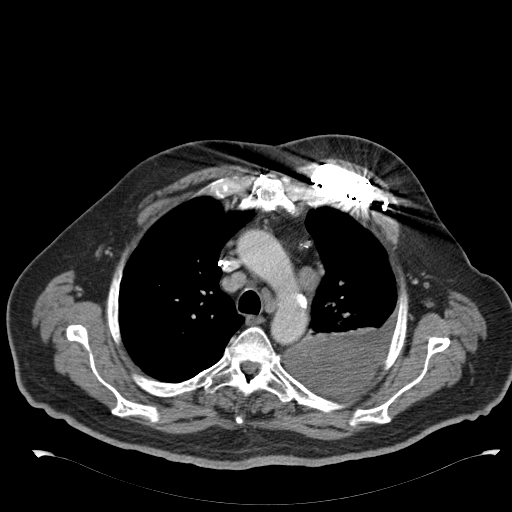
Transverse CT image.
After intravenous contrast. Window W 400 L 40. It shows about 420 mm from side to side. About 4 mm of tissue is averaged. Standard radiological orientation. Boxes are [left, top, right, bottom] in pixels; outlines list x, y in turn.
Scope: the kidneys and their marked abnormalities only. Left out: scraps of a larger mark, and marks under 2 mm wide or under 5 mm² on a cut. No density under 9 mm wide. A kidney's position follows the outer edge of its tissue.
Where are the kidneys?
This slice is about 20 cm above the level of the kidneys and shows no kidney.
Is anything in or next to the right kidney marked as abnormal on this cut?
No.
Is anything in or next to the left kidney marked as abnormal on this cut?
No.